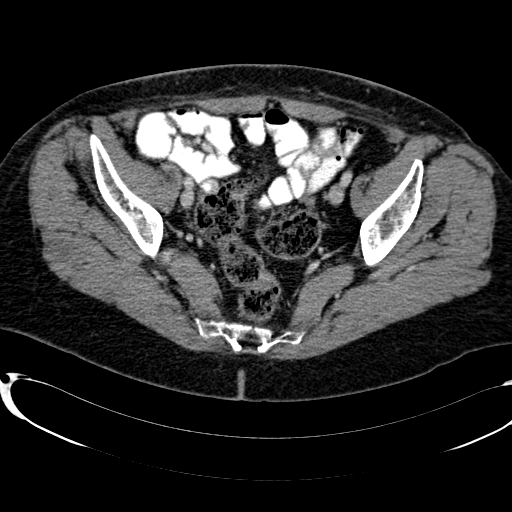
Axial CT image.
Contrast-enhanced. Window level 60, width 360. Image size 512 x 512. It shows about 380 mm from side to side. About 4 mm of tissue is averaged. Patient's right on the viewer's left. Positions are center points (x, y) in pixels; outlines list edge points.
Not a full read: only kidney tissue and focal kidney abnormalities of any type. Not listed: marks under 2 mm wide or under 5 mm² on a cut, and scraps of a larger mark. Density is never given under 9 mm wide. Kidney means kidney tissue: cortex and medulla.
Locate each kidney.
This slice is roughly 8 cm below the level of the kidneys and shows no kidney.
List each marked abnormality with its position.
None.